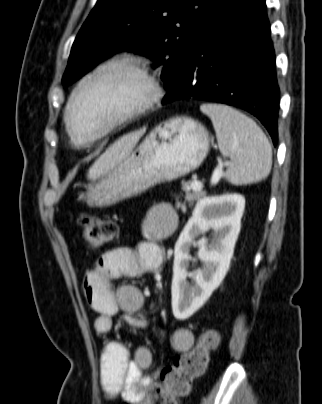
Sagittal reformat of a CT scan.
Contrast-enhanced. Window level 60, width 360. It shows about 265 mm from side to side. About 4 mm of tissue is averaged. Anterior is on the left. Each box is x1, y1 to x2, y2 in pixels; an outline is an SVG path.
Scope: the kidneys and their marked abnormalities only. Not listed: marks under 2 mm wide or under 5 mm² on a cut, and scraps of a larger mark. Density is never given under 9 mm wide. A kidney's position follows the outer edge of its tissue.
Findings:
The left renal parenchyma is at x1=169 y1=191 x2=247 y2=322.
No lesion is recorded in the left kidney on this cut.